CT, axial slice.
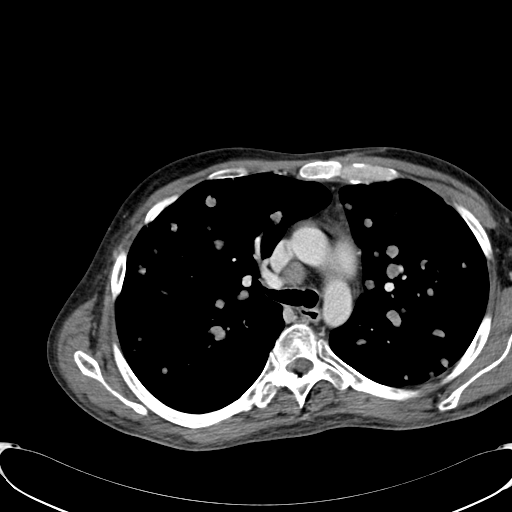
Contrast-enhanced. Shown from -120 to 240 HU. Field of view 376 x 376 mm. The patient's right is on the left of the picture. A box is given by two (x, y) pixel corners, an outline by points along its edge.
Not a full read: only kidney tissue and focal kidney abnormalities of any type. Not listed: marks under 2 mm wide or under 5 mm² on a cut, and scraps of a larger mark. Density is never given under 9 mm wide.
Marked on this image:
No kidney is on this slice, which lies about 17 cm above the level of the kidneys.